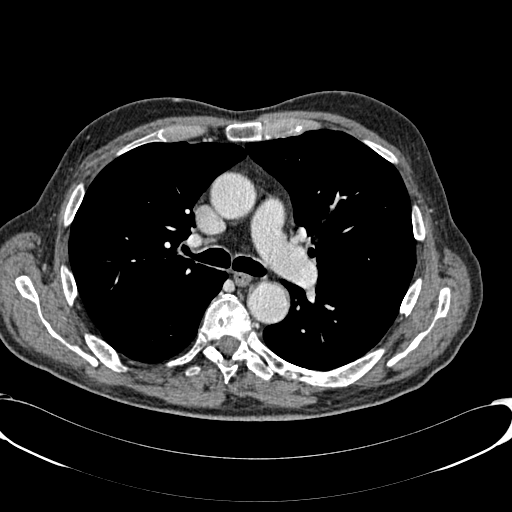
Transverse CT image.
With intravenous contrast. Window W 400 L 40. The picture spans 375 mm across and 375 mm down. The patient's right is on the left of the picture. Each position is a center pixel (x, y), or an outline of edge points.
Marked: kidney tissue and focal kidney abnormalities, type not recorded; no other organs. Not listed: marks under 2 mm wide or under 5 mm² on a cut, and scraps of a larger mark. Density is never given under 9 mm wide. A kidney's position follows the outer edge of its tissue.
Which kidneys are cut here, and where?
The slice lies above the level of the kidneys, by about 16 cm; no kidney tissue is cut.
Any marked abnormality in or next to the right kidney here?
No.
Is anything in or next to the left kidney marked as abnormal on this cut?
No.